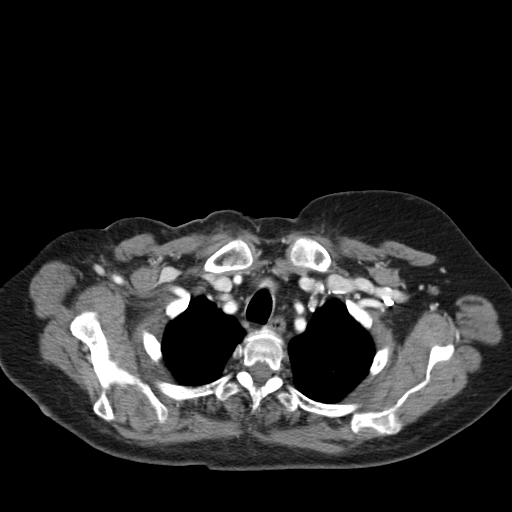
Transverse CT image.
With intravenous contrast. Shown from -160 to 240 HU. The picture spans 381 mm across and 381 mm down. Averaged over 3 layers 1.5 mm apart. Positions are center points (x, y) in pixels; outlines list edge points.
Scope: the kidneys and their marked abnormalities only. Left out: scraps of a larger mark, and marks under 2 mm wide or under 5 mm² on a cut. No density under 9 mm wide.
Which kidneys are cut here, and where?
This slice is about 18 cm above the level of the kidneys and shows no kidney.
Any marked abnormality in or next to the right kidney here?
No.
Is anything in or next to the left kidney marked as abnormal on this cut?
No.